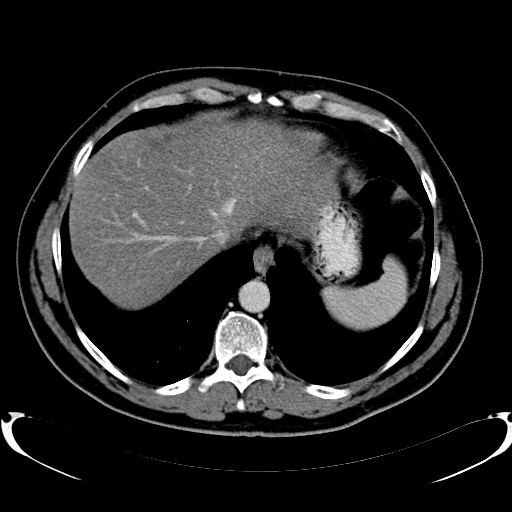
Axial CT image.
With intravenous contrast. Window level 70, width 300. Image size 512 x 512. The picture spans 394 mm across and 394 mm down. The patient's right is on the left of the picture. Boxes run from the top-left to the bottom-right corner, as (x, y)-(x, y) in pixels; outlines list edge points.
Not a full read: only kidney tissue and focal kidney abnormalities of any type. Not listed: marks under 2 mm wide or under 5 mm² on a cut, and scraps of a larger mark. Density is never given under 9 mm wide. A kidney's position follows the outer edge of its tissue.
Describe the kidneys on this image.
This slice is roughly 5 cm above the level of the kidneys and shows no kidney.